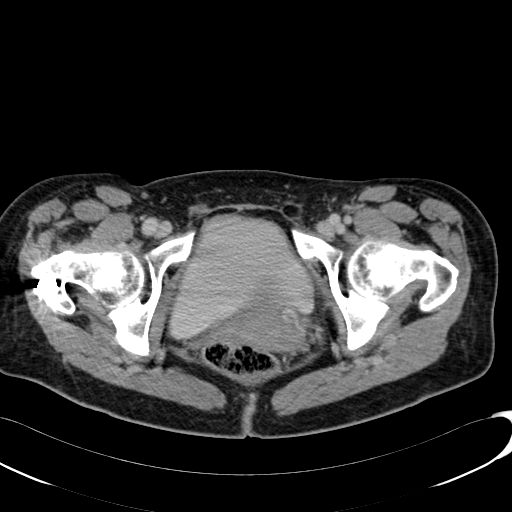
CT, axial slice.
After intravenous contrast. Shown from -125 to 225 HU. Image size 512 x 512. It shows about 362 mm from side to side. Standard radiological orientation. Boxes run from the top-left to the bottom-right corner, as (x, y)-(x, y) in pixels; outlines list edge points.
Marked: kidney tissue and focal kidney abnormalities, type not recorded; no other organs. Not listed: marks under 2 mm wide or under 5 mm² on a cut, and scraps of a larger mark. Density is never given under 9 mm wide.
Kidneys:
No kidney is on this slice, which lies about 20 cm below the level of the kidneys.